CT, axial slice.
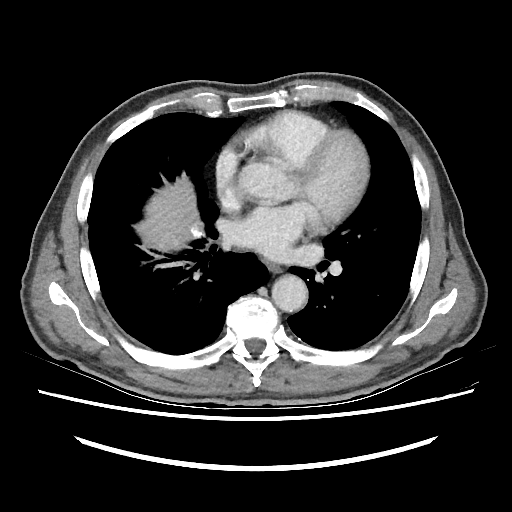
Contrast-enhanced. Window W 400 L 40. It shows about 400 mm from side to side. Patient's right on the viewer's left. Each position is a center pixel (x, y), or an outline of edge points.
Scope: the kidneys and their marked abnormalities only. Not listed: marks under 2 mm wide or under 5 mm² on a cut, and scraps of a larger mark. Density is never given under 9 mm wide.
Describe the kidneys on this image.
No kidney is on this slice, which lies roughly 10 cm above the level of the kidneys.